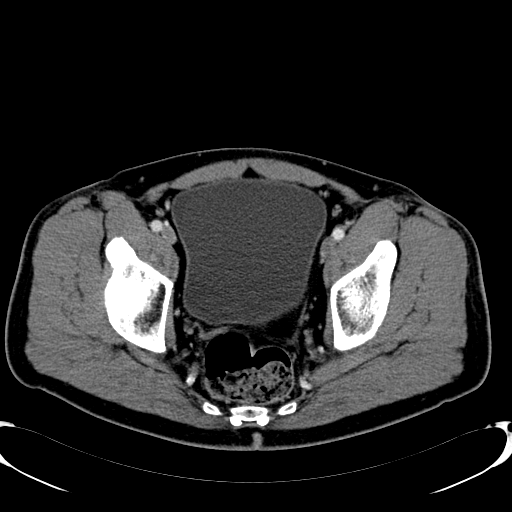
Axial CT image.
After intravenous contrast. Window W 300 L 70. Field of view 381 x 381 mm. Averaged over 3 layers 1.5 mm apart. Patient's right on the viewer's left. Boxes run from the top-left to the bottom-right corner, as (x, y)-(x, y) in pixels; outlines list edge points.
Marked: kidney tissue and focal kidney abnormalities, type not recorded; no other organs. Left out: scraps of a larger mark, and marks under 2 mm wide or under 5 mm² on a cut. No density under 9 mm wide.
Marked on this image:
The slice lies below the level of the kidneys, by roughly 17 cm; no kidney tissue is cut.